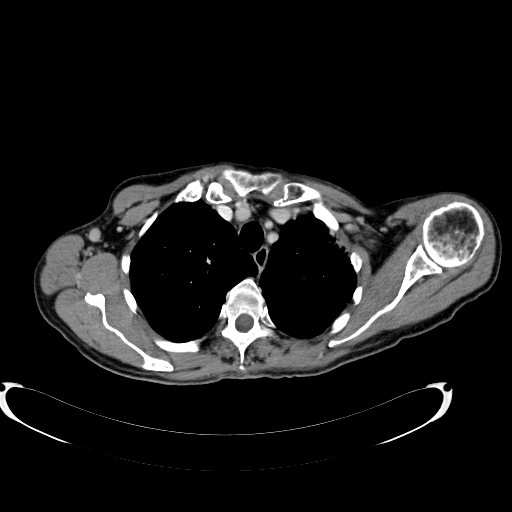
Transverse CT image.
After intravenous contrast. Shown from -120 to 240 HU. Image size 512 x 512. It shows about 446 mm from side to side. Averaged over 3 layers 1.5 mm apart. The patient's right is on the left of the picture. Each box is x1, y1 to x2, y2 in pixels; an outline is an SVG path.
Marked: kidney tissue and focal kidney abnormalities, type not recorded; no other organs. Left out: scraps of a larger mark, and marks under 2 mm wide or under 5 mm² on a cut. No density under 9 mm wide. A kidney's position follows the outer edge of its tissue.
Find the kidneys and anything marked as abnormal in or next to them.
No kidney is on this slice, which lies about 24 cm above the level of the kidneys.